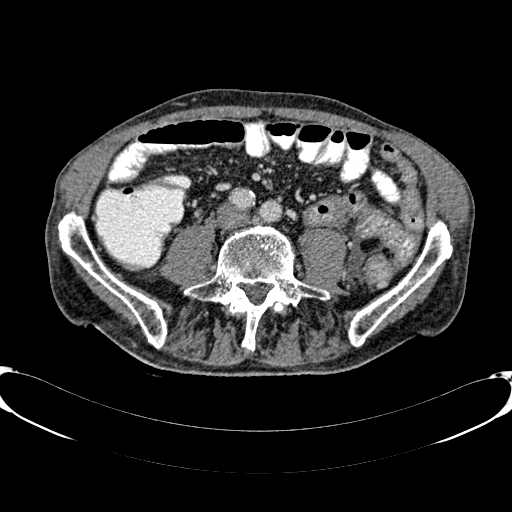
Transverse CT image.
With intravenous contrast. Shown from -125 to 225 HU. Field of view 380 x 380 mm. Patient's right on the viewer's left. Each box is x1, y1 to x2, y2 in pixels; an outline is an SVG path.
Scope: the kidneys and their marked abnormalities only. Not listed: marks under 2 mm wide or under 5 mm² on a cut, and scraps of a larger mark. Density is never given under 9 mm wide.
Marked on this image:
The slice lies below the level of the kidneys, by roughly 6 cm; no kidney tissue is cut.